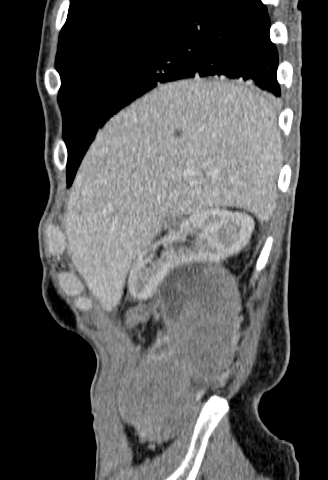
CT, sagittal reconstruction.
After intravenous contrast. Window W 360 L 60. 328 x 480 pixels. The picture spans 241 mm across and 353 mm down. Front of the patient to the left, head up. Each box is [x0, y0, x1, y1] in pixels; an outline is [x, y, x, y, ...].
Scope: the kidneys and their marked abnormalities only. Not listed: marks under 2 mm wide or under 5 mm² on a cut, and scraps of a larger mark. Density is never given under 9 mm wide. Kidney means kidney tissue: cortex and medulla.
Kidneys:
Right kidney [126, 206, 256, 304].
No focal abnormality is recorded in the right kidney on this cut.